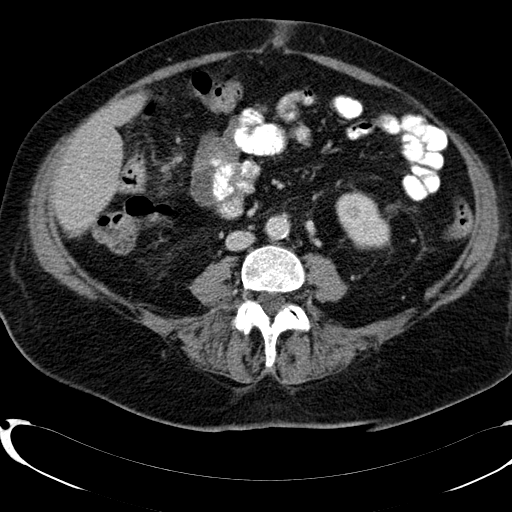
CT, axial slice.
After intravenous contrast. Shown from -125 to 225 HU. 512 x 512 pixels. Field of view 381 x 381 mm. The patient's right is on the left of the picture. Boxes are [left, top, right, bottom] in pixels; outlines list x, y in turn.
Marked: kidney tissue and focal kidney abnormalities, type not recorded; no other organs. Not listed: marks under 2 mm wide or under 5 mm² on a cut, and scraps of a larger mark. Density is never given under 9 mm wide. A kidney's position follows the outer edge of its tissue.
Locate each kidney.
No right kidney on this image. Left kidney [334, 190, 393, 251].
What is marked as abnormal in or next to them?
The left kidney shows no marked focal abnormality here.